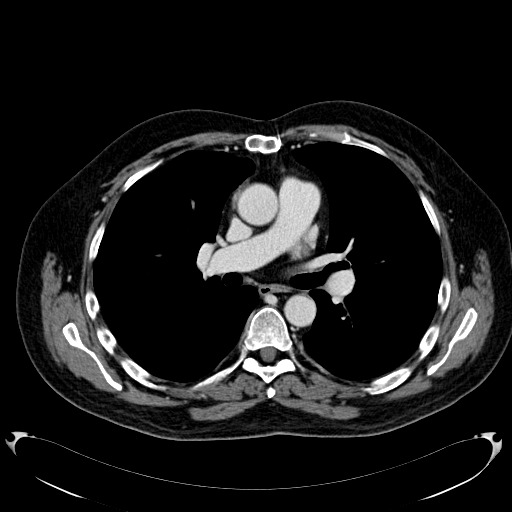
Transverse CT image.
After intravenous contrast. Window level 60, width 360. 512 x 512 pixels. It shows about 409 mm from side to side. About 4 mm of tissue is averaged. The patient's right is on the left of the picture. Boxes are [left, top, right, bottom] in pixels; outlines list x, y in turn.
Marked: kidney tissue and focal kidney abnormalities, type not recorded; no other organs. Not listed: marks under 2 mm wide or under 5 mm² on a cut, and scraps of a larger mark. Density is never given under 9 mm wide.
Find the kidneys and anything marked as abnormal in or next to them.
This slice is roughly 13 cm above the level of the kidneys and shows no kidney.